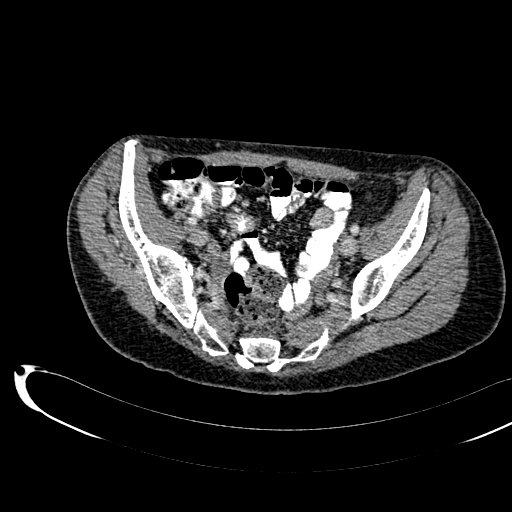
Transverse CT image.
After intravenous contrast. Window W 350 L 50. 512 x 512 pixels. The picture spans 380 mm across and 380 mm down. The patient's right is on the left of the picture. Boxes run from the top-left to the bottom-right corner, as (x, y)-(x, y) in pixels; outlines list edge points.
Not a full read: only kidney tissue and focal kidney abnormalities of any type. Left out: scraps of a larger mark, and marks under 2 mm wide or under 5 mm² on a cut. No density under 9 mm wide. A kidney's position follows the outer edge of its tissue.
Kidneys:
No kidney is on this slice, which lies about 13 cm below the level of the kidneys.